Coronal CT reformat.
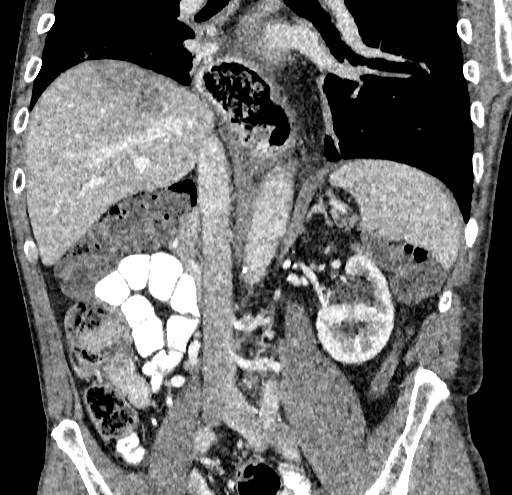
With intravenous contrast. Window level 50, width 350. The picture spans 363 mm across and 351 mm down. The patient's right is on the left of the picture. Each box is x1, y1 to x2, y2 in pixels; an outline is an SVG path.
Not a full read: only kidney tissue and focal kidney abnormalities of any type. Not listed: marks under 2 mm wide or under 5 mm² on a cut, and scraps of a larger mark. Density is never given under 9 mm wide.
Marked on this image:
The right kidney is not seen on this cut. Left kidney tissue: outline M358 253H362L375 267L379 269L380 273L386 282L392 298V302L394 304V326L392 328L391 335L388 338L385 346L373 358L361 363H345L332 357L323 346L319 337V333L317 331V314L323 307L346 306L348 308H353L359 302L365 303L370 302L372 300L370 281L362 275L349 274L345 270L346 264L350 260L355 258Z.
The left kidney shows no marked abnormality here.